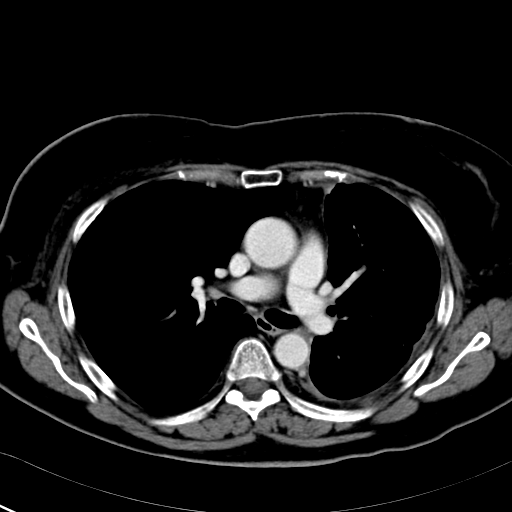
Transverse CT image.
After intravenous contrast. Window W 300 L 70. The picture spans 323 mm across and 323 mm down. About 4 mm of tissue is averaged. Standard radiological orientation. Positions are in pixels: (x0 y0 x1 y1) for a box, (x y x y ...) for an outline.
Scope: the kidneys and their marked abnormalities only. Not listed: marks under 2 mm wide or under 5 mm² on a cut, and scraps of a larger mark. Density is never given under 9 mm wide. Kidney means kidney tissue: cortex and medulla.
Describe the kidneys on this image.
This slice is about 16 cm above the level of the kidneys and shows no kidney.